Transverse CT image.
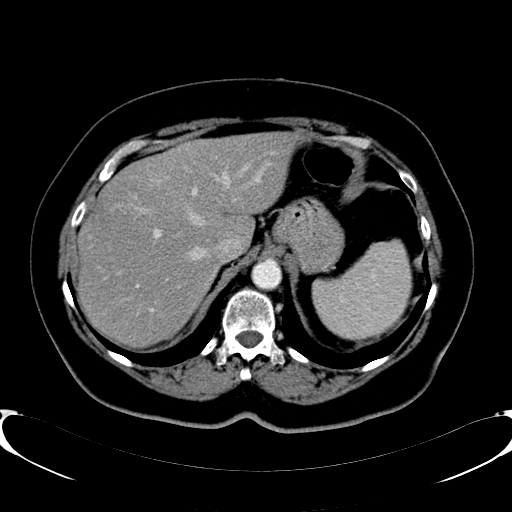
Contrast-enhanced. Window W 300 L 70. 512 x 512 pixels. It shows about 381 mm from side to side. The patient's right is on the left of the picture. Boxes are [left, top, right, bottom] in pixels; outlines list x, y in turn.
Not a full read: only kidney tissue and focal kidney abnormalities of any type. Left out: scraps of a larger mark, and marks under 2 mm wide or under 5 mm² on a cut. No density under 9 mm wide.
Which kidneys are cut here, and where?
This slice is roughly 3 cm above the level of the kidneys and shows no kidney.
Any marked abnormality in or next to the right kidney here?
No.
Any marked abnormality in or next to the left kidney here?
No.